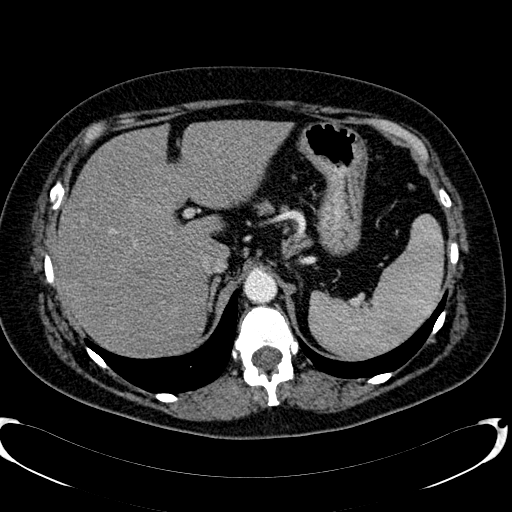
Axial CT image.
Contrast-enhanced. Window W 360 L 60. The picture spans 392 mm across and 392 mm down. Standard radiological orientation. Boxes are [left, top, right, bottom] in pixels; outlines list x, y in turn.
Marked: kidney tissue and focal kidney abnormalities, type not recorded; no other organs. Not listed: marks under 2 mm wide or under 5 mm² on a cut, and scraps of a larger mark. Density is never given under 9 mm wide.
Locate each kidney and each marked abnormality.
The slice lies above the level of the kidneys, by roughly 3 cm; no kidney tissue is cut.